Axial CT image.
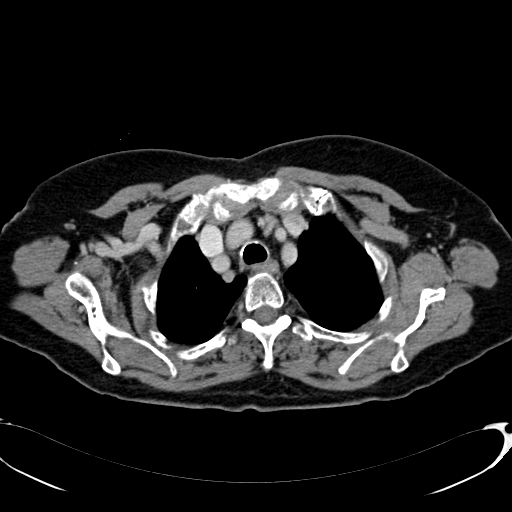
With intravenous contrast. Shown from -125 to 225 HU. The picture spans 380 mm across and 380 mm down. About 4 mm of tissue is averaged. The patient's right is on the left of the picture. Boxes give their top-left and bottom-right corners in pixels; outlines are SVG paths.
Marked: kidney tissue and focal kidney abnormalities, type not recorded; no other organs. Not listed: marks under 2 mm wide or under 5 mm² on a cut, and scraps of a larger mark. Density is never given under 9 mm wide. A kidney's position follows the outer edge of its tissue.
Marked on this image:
The slice lies above the level of the kidneys, by roughly 23 cm; no kidney tissue is cut.